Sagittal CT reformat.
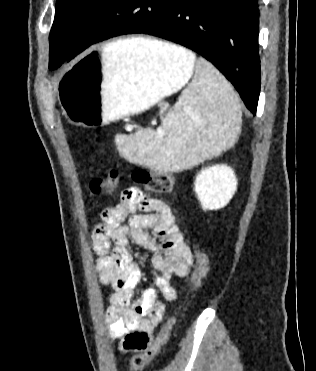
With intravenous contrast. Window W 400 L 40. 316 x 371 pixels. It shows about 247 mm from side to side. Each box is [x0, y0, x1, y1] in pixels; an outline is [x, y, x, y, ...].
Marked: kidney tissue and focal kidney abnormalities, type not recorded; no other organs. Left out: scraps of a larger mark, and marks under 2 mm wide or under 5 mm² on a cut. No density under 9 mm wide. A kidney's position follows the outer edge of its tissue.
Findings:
Left kidney [192, 161, 240, 211].
No focal lesion is recorded in the left kidney on this cut.